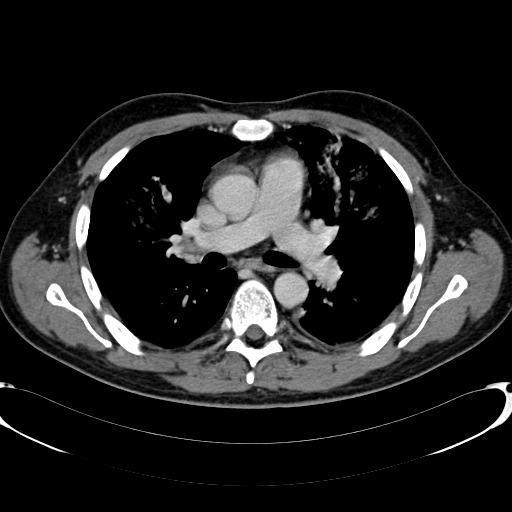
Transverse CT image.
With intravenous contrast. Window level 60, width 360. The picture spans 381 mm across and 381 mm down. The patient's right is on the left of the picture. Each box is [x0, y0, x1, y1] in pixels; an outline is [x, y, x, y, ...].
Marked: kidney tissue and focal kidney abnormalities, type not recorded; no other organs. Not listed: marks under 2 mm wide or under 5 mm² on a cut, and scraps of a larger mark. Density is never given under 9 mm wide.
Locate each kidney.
The slice lies above the level of the kidneys, by roughly 14 cm; no kidney tissue is cut.
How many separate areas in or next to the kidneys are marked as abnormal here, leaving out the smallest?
None.